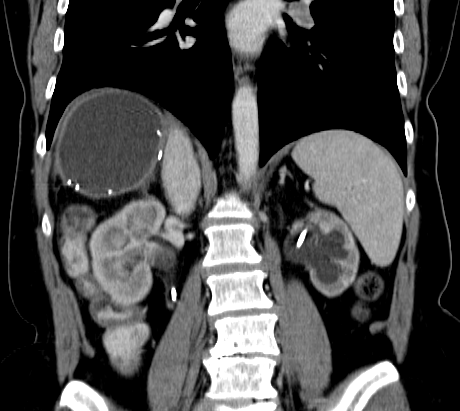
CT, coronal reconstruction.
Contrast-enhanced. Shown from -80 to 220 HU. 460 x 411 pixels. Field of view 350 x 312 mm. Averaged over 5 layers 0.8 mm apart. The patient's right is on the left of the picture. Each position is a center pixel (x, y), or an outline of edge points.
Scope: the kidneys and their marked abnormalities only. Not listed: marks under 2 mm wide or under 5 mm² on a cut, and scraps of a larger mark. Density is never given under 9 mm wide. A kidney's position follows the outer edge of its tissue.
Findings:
Right kidney tissue: outline (135, 201) (156, 202) (162, 206) (165, 210) (165, 215) (157, 231) (146, 238) (146, 242) (141, 244) (136, 254) (136, 255) (140, 259) (144, 260) (149, 267) (150, 284) (148, 293) (138, 303) (129, 306) (123, 306) (117, 304) (106, 294) (103, 287) (95, 278) (94, 272) (92, 270) (93, 256) (91, 253) (90, 241) (97, 227) (114, 213). Left kidney tissue: outline (316, 210) (329, 211) (337, 215) (343, 221) (353, 236) (360, 254) (358, 272) (354, 282) (341, 296) (337, 296) (335, 298) (327, 298) (324, 296) (314, 286) (311, 281) (310, 273) (314, 270) (323, 282) (335, 282) (339, 273) (337, 269) (338, 260) (345, 254) (345, 252) (341, 248) (344, 241) (343, 238) (338, 232) (325, 233) (320, 229) (319, 226) (315, 223) (314, 219) (311, 217) (312, 212).
No focal abnormality is recorded in either kidney on this cut.